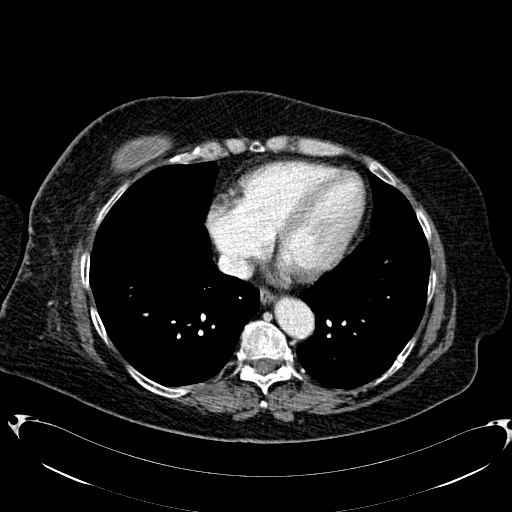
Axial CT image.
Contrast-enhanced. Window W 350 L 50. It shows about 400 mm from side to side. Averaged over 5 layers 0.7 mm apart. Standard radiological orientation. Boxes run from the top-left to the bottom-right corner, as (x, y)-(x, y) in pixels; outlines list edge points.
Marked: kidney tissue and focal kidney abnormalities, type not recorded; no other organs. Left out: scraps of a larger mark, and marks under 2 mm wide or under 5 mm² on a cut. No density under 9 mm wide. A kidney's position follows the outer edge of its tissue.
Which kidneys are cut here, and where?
No kidney is on this slice, which lies about 9 cm above the level of the kidneys.
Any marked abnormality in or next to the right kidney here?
No.
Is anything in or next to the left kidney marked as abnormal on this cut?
No.